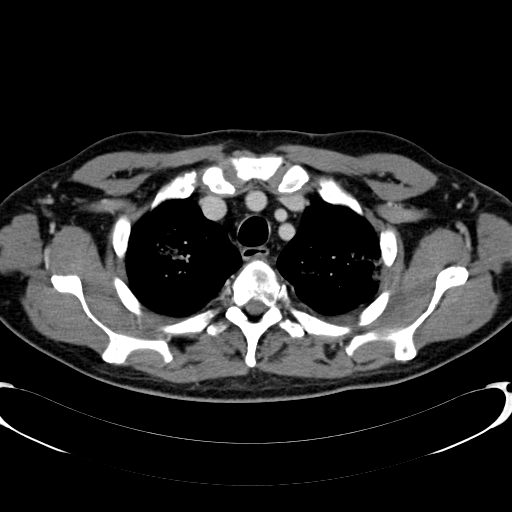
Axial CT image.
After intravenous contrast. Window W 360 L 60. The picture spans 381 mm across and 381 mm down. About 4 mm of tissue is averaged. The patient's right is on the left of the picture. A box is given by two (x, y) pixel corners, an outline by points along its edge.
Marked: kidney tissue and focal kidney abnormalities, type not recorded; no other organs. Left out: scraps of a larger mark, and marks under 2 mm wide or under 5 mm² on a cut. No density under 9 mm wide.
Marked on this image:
No kidney is on this slice, which lies about 20 cm above the level of the kidneys.